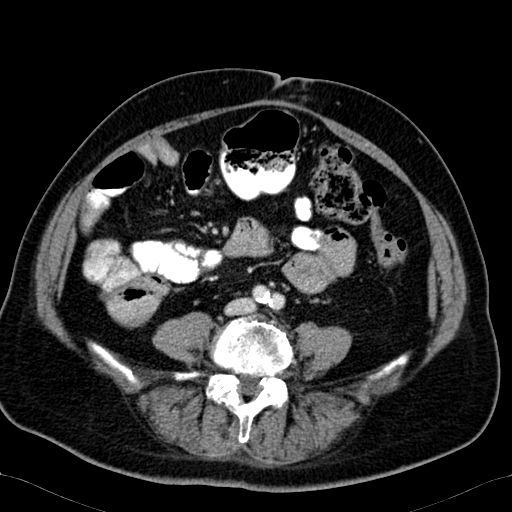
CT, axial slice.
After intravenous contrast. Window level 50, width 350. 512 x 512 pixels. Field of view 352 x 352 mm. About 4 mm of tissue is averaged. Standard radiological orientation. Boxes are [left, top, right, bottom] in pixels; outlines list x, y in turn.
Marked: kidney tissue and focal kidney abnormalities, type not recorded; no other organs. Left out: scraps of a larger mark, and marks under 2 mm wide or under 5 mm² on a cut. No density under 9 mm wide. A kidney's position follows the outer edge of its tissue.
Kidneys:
No kidney is on this slice, which lies less than 3 cm below the level of the kidney.